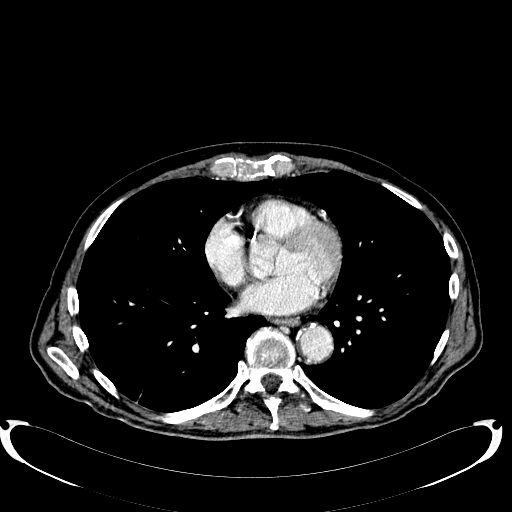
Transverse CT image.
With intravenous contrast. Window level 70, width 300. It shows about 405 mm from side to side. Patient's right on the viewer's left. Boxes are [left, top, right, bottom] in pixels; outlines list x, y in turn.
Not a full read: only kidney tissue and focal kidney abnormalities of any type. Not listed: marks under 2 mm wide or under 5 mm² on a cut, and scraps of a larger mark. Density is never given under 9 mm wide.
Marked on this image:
This slice is about 12 cm above the level of the kidney and shows no kidney.